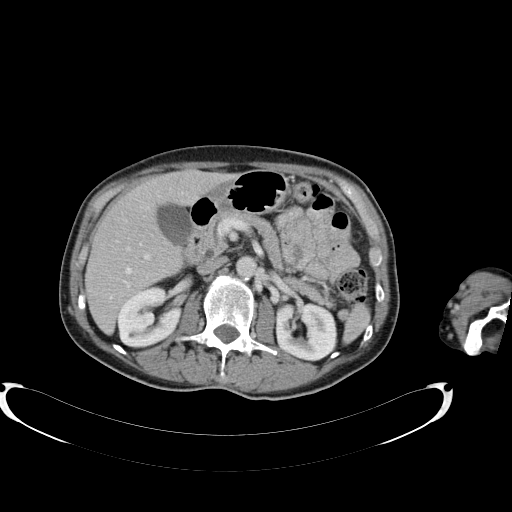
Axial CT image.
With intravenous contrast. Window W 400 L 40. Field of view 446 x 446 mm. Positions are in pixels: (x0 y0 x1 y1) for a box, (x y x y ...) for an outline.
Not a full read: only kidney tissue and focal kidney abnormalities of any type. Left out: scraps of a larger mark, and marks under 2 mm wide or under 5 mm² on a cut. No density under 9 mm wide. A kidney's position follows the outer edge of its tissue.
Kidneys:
Right kidney tissue: outline (149 288 161 288 165 291 162 304 158 307 153 307 151 309 154 313 153 324 154 325 158 321 158 317 160 315 174 308 181 309 179 322 173 332 163 340 147 347 129 347 123 342 121 335 119 334 118 314 128 298); the slice crosses its middle third. Left kidney tissue: outline (283 305 290 305 294 309 292 318 289 318 289 324 291 327 291 335 296 339 309 338 307 338 307 326 301 320 303 310 306 305 319 305 324 309 328 310 333 316 336 332 336 345 333 351 323 359 317 361 306 361 294 356 281 348 277 342 276 325 277 311), at the level of its middle third.
Right renal focal lesion, at (129 333 135 338); smaller than 5 mm in this plane.
No focal lesion is recorded in the left kidney on this cut.